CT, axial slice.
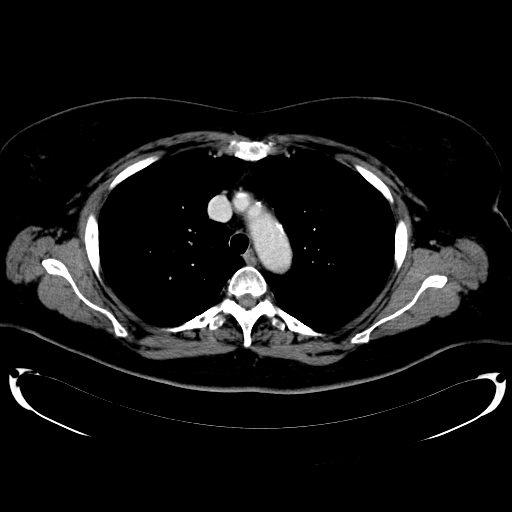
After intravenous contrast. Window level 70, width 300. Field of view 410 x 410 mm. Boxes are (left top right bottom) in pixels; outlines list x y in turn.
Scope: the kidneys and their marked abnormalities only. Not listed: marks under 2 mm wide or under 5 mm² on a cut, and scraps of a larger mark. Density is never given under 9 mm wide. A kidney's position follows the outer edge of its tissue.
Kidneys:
No kidney is on this slice, which lies roughly 26 cm above the level of the kidney.